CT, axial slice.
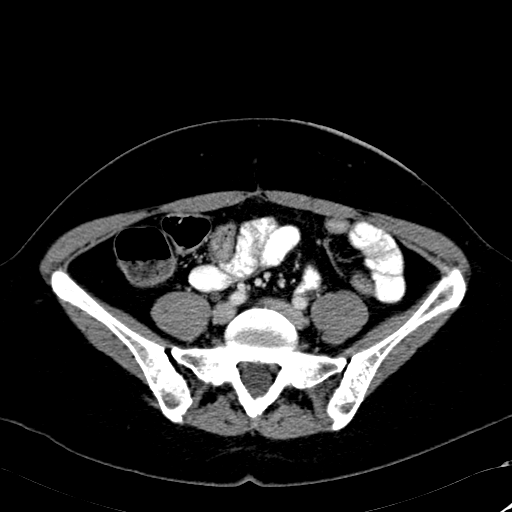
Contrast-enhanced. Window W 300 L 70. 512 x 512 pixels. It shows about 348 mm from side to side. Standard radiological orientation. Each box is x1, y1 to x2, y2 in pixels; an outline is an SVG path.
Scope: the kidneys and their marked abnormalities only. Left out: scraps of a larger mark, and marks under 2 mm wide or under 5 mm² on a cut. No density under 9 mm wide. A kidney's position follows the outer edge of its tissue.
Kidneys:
The slice lies below the level of the kidneys, by less than 3 cm; no kidney tissue is cut.